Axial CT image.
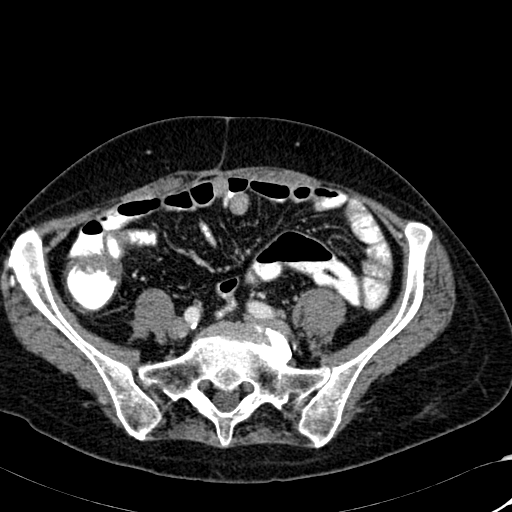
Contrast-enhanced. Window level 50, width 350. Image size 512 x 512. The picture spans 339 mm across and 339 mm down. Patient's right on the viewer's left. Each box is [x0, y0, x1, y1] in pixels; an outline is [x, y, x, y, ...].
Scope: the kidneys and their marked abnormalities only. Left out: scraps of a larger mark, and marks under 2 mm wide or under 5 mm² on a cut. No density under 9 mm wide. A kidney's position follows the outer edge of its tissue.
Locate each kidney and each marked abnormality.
No kidney is on this slice, which lies roughly 7 cm below the level of the kidney.